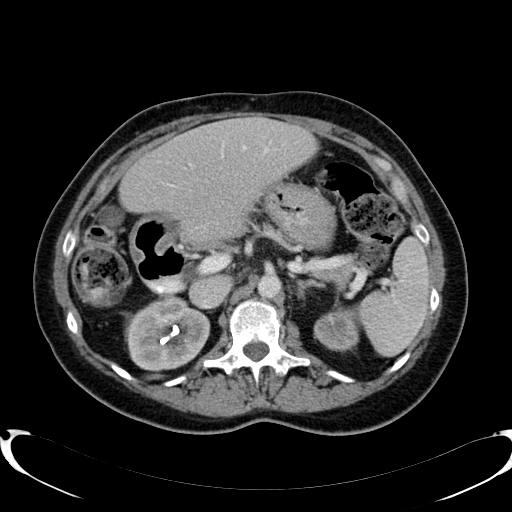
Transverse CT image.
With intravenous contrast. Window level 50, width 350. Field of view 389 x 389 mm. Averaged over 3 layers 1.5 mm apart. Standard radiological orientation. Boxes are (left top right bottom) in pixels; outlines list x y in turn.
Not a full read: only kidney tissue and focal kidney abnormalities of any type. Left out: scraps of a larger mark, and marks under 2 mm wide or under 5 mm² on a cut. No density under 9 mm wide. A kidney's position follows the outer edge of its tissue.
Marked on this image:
Right kidney tissue: outline (172 297 178 297 189 308 203 313 210 324 208 338 200 351 190 361 175 369 164 371 151 371 141 368 133 361 127 350 126 335 128 323 133 315 141 309 158 301). Left kidney tissue: outline (336 311 349 312 354 318 359 328 359 340 357 344 347 350 329 349 328 347 322 345 314 335 316 322 321 317 327 315 328 313), cut through its upper pole.
No focal lesion is recorded in either kidney on this cut.